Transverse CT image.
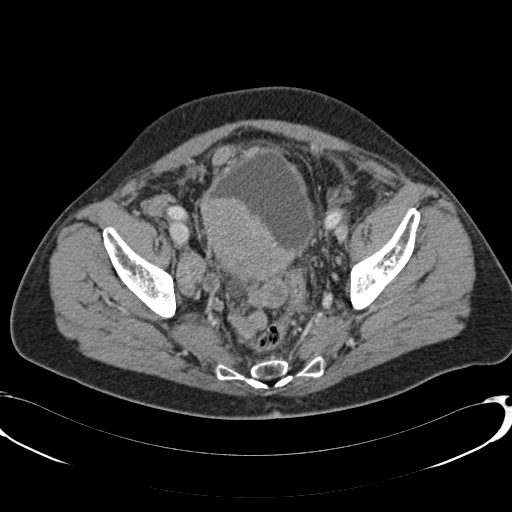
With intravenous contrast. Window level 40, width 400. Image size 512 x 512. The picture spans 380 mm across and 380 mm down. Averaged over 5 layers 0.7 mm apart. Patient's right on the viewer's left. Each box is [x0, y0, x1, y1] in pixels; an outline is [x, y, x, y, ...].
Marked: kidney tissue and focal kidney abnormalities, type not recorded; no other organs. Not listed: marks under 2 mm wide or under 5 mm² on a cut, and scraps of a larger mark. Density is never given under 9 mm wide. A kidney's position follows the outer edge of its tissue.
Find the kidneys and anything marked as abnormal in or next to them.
The slice lies below the level of the kidneys, by about 12 cm; no kidney tissue is cut.